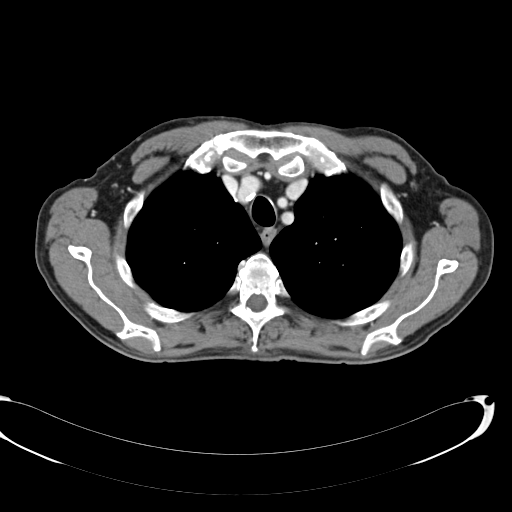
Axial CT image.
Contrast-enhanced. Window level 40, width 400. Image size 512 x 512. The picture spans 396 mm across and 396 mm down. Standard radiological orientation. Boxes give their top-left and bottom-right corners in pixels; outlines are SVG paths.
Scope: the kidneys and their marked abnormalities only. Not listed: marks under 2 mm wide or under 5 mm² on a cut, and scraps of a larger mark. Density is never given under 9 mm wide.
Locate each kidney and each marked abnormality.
This slice is roughly 22 cm above the level of the kidney and shows no kidney.